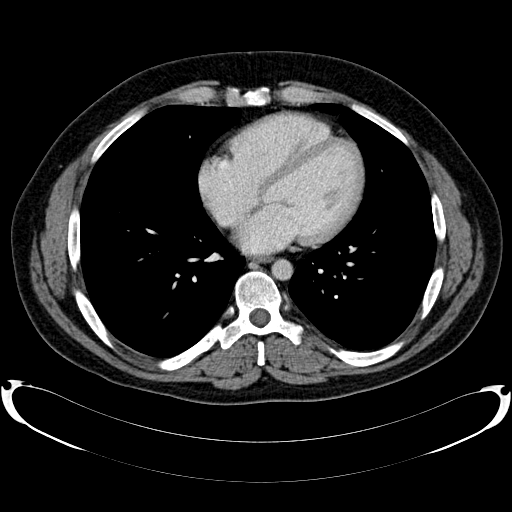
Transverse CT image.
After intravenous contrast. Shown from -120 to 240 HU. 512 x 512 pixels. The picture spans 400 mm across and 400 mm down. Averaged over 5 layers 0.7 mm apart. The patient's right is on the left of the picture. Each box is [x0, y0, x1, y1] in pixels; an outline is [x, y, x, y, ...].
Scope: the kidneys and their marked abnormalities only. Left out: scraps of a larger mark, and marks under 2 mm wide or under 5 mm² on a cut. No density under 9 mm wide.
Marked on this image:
The slice lies above the level of the kidneys, by roughly 12 cm; no kidney tissue is cut.